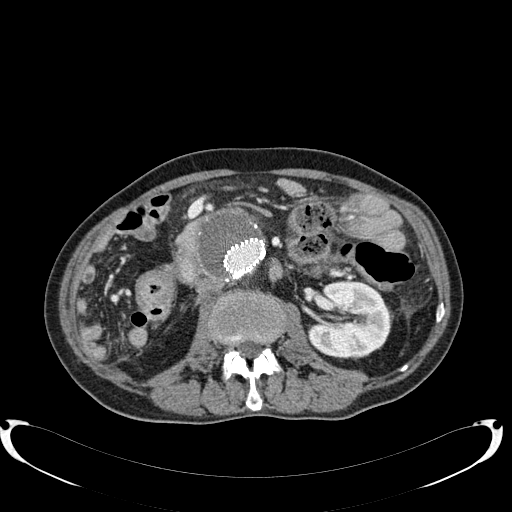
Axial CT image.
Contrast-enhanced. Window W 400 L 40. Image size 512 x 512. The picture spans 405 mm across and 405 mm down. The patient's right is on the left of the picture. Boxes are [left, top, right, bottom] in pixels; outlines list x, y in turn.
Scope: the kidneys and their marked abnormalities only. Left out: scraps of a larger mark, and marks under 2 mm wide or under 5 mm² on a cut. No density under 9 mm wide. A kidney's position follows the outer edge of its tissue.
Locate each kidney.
The right kidney is absent. Left kidney [308, 280, 393, 360]; the slice crosses its interpolar region.
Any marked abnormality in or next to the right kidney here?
No.
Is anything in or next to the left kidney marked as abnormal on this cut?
None to list on this cut.